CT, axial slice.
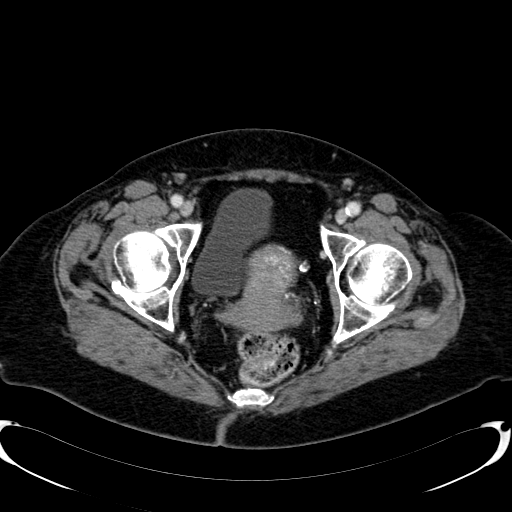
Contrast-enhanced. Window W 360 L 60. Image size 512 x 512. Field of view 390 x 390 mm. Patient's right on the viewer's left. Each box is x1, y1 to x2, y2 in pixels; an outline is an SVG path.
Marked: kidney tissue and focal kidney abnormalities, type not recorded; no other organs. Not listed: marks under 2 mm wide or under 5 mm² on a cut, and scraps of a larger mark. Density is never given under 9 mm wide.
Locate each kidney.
This slice is about 16 cm below the level of the kidney and shows no kidney.
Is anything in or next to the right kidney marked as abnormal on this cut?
No.
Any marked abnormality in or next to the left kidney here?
No.